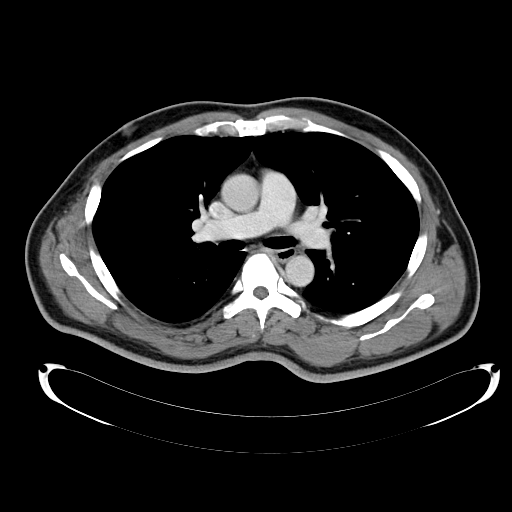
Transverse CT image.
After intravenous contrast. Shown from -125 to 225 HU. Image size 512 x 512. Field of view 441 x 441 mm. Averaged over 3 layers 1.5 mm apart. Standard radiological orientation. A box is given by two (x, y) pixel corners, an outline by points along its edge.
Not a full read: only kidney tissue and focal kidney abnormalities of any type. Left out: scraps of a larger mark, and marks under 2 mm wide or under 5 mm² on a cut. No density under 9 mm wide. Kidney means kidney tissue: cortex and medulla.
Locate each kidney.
This slice is about 14 cm above the level of the kidneys and shows no kidney.
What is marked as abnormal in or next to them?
None.